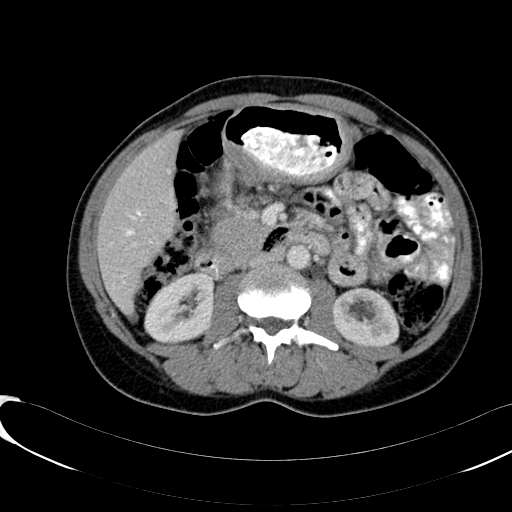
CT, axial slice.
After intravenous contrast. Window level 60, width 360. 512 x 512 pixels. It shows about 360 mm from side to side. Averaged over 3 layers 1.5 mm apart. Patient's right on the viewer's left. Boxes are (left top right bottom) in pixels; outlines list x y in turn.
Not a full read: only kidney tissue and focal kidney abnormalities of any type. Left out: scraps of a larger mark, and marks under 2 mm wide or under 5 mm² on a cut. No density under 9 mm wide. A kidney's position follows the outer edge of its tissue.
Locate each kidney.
Right kidney tissue: outline (195 273 206 274 210 277 210 279 213 282 213 312 212 316 210 317 209 329 201 336 193 338 192 340 177 341 175 343 174 341 156 340 150 334 146 333 144 321 146 311 148 310 148 307 151 305 152 300 162 290 170 286 176 279 180 279 183 276). Left kidney tissue: outline (353 289 370 289 374 292 383 294 385 298 388 300 388 302 393 307 395 313 397 314 398 326 400 327 400 334 398 335 398 338 395 341 395 343 391 344 390 346 384 347 366 347 361 346 360 344 353 343 341 334 341 332 338 330 336 323 336 314 334 313 336 310 337 299 341 294); the slice crosses its lower pole.
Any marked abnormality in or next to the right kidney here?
No. No focal abnormality is marked in the right kidney on this image.
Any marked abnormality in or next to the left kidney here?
No. No focal lesion is recorded in the left kidney on this cut.